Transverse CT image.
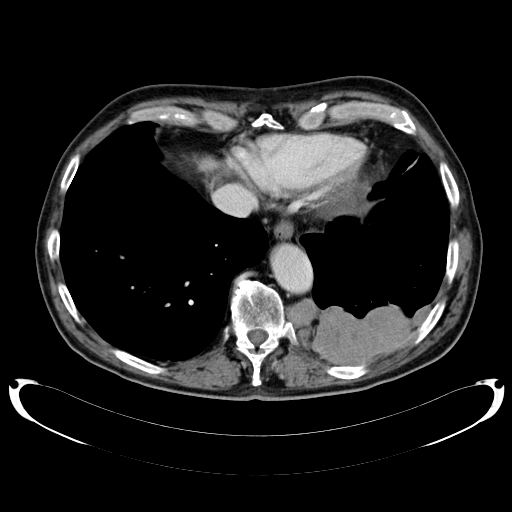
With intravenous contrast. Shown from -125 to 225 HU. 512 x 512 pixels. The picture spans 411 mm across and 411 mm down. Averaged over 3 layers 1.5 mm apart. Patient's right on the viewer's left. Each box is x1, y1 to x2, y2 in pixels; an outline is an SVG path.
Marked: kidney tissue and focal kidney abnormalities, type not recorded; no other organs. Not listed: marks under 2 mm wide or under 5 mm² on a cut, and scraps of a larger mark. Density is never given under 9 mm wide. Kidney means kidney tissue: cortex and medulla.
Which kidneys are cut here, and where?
No kidney is on this slice, which lies roughly 6 cm above the level of the kidneys.
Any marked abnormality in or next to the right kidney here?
No.
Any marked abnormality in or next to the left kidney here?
No.